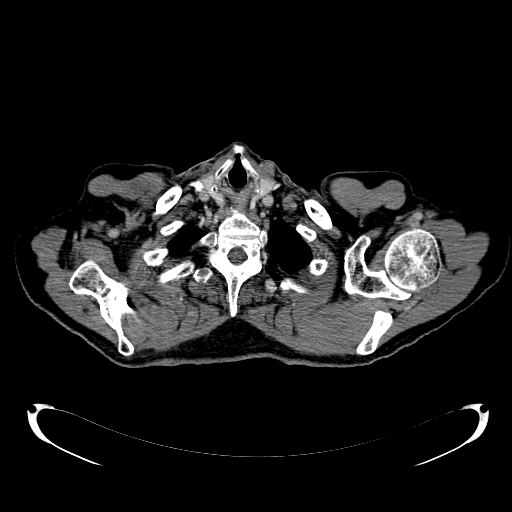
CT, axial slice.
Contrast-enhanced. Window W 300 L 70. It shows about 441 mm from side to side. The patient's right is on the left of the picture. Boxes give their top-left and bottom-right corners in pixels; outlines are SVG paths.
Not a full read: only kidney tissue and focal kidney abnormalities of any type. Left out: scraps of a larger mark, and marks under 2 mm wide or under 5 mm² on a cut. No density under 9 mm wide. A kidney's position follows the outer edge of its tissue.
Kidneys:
No kidney is on this slice, which lies about 26 cm above the level of the kidneys.